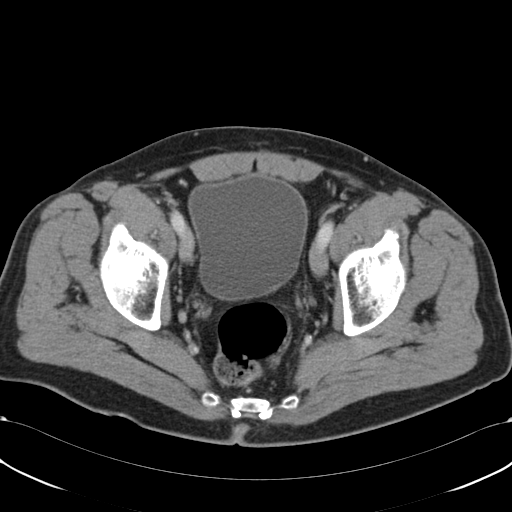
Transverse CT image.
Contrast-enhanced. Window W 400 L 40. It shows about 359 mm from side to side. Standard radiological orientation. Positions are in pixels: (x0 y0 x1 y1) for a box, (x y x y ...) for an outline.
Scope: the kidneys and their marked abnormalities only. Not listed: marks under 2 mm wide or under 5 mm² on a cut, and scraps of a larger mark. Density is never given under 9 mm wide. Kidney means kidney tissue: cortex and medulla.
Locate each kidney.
The slice lies below the level of the kidneys, by roughly 13 cm; no kidney tissue is cut.
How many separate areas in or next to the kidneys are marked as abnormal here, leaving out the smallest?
None.